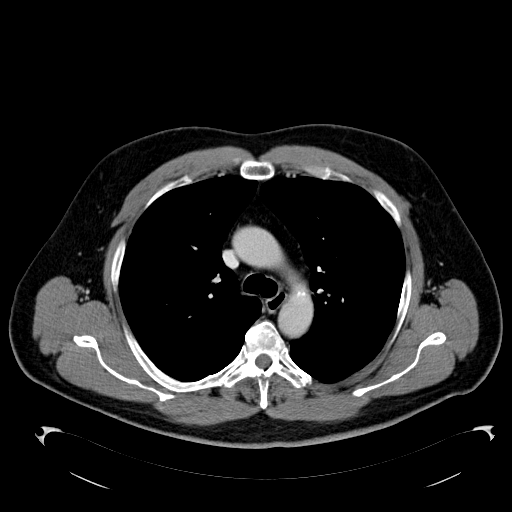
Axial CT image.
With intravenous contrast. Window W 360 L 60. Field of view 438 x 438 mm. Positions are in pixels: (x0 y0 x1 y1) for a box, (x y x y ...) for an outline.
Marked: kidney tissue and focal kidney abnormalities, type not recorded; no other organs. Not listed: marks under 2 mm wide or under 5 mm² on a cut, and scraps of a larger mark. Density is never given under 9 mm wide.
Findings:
The slice lies above the level of the kidneys, by roughly 20 cm; no kidney tissue is cut.